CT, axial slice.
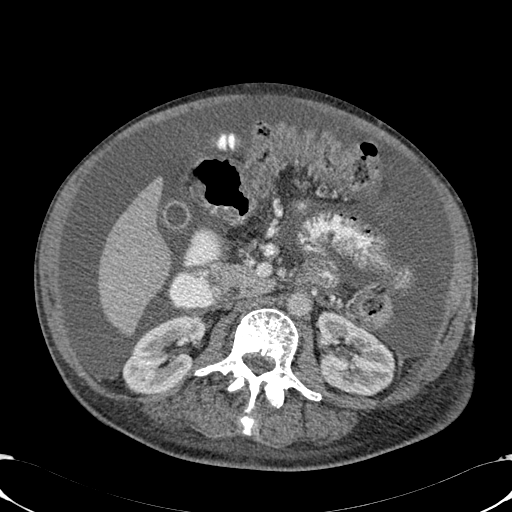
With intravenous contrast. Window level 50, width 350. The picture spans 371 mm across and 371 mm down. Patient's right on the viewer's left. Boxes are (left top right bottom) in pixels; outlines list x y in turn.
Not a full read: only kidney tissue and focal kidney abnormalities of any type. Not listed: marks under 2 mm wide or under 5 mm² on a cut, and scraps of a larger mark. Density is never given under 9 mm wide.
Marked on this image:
Right kidney (122 315 208 397), at the level of its middle third. Left kidney (317 311 397 396).
No focal abnormality is marked in either kidney on this image.